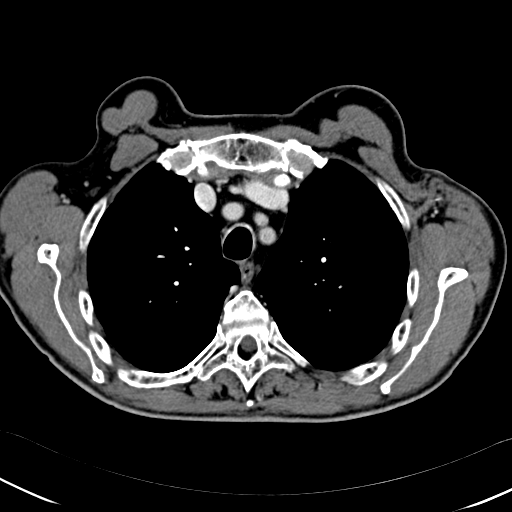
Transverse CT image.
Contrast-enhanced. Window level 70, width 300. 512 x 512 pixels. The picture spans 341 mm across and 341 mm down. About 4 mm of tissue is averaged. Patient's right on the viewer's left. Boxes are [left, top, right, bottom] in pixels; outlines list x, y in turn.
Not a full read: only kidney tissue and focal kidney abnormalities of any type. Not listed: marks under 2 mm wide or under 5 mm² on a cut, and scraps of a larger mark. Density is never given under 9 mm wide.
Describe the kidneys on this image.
The slice lies above the level of the kidneys, by about 19 cm; no kidney tissue is cut.